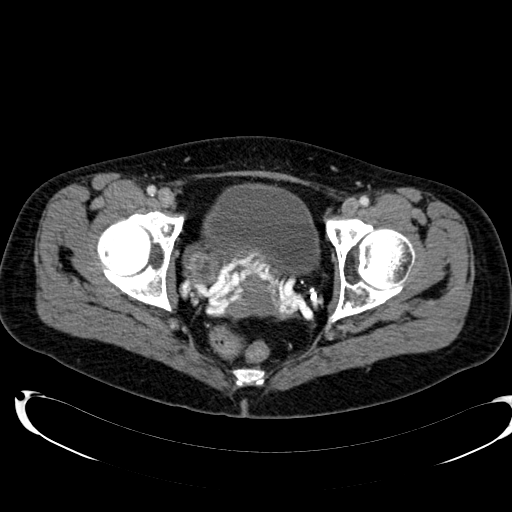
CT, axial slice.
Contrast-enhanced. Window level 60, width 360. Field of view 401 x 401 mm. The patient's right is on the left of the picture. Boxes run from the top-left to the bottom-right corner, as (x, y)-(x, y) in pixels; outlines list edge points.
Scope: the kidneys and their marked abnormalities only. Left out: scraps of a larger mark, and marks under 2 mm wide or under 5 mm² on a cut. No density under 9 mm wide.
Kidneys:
This slice is about 12 cm below the level of the kidneys and shows no kidney.